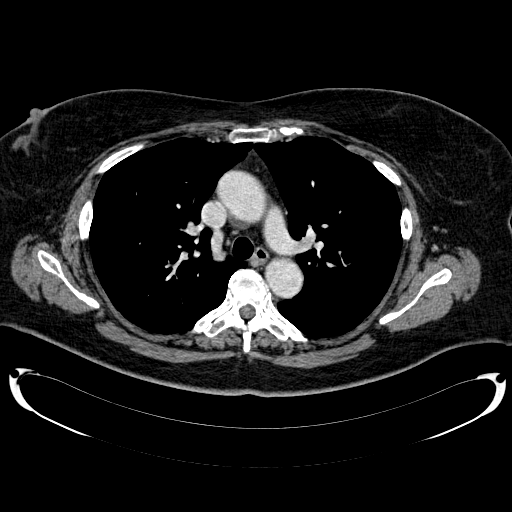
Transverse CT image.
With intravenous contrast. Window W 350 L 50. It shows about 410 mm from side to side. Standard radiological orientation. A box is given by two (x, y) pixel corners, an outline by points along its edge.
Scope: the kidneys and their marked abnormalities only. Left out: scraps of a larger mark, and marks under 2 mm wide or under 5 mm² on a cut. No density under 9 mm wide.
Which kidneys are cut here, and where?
The slice lies above the level of the kidney, by about 23 cm; no kidney tissue is cut.
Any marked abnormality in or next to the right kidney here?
No.
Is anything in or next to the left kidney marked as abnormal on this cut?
No.